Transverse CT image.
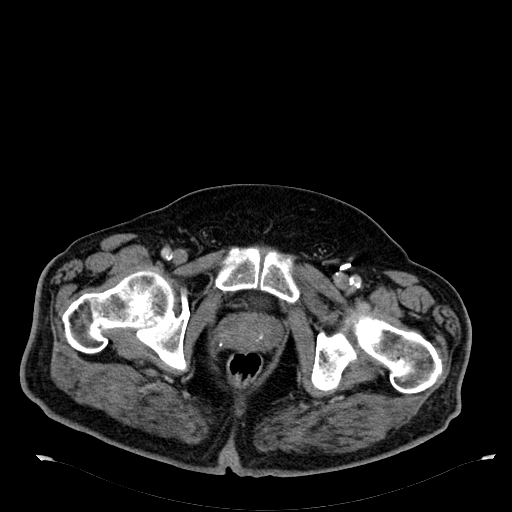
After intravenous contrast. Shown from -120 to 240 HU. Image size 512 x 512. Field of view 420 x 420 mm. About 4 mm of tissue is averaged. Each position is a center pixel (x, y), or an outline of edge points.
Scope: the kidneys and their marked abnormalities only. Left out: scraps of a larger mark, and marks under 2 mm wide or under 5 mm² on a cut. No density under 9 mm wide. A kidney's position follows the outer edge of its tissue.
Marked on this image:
This slice is roughly 21 cm below the level of the kidneys and shows no kidney.